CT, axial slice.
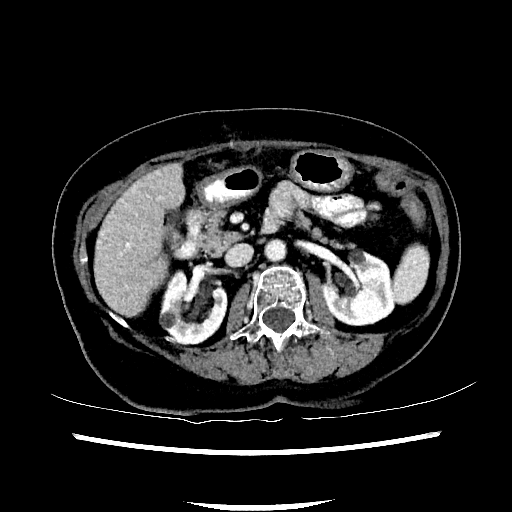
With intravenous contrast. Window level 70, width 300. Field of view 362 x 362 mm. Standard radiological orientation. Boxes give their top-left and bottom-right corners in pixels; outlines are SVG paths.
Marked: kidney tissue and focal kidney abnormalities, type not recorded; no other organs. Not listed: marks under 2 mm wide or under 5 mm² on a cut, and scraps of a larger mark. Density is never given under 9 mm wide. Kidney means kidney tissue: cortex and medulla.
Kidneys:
Right kidney tissue: outline M175 273L183 274L187 280L188 289L183 297L178 313L186 321L190 323H201L205 322L209 318L210 314L215 307L216 301L214 292L218 287L224 289L227 295V311L223 322L213 334L205 341L199 344L188 345L180 343L171 333L167 331L177 323L178 320L176 316L173 312H166L161 314L162 302L166 295L169 282Z. Left kidney tissue: outline M363 253L378 259L387 266L391 293L395 306L392 312V309L391 312L383 318L380 320H376L371 324L360 326L343 324L345 322L336 318L331 312L324 298L323 289L326 285H332L336 293L340 295L346 302L352 303V305L353 302L359 300L364 295L365 290L368 287L362 281L359 275V270L353 264H360L364 261L365 259Z, at the level of its interpolar region.
- Focal abnormality of the right kidney, lateral part, 13 x 13 mm, at x1=159 y1=311 x2=179 y2=331; attenuation near 20 HU, darker than the nearby kidney tissue (about 130 HU).
- 12 x 11 mm focal abnormality of the left kidney, anterior part, at x1=347 y1=248 x2=366 y2=265; attenuation near 15 HU, near water density.